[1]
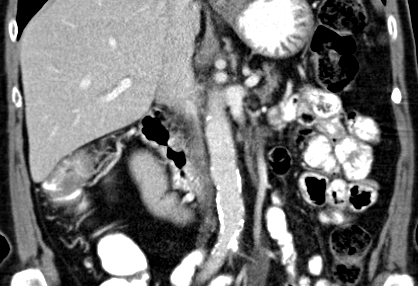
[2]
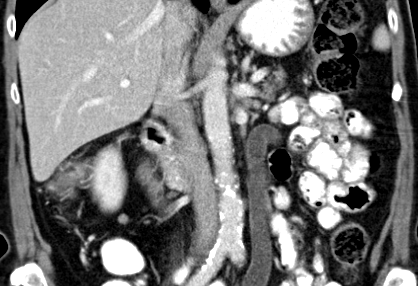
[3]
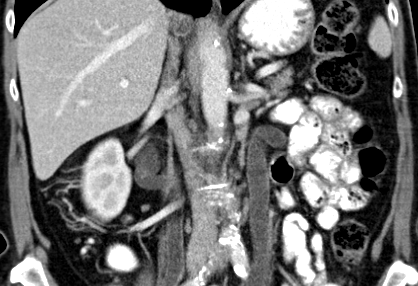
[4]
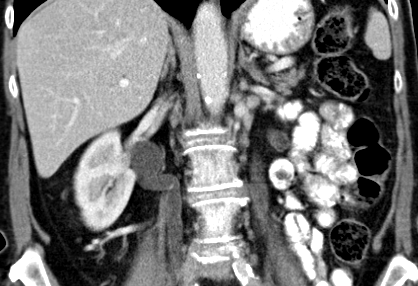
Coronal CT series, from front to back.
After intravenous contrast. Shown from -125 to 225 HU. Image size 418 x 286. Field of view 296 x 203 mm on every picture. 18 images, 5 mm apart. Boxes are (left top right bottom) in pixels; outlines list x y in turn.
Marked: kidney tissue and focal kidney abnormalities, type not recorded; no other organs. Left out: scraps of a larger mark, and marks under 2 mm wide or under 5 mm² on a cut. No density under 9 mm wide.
The right kidney comes into view on image 2. No abnormality is marked on images 1 to 4.
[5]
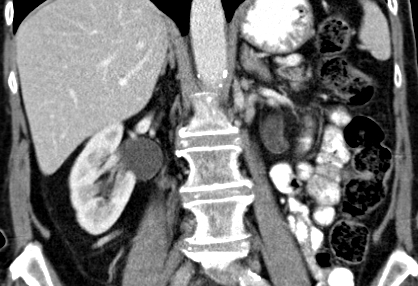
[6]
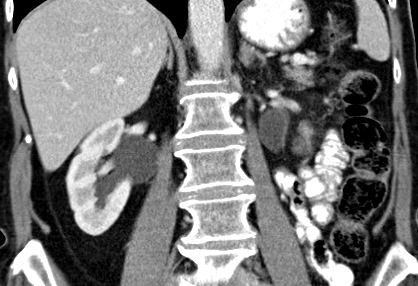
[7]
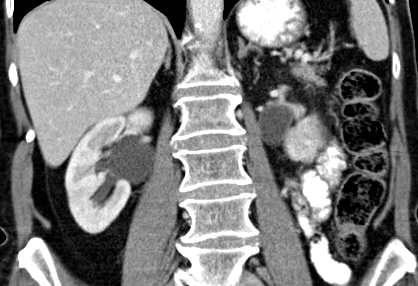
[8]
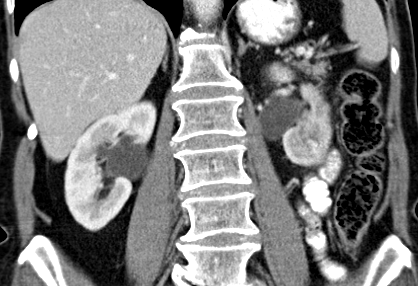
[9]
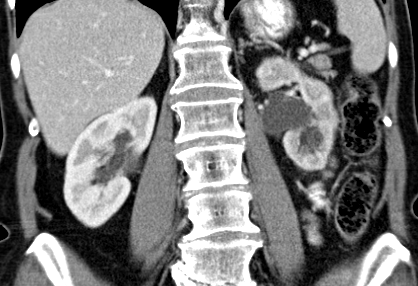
The left kidney comes into view on image 7. Image 5: right kidney (68 119 137 237). Images 5 to 9: no abnormality recorded.
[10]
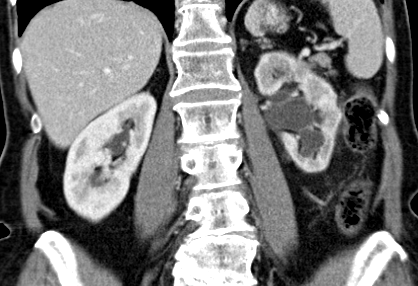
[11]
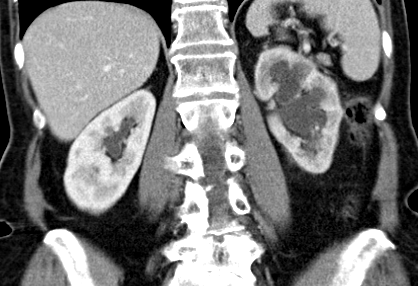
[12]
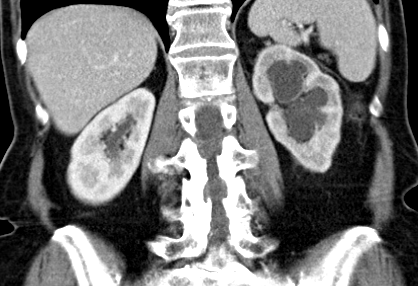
On image 10, right kidney (61 90 159 223) and left kidney (253 50 345 176). The right kidney has an abnormality of 7 x 6 mm, at the junction of the mid portion and upper pole, on image 11 at (103 125 115 135).
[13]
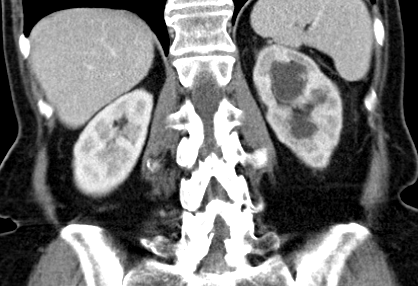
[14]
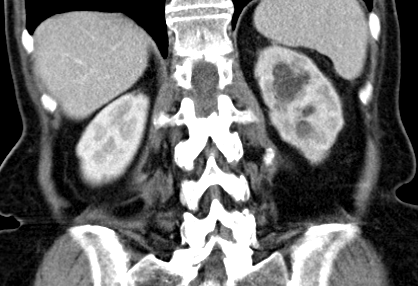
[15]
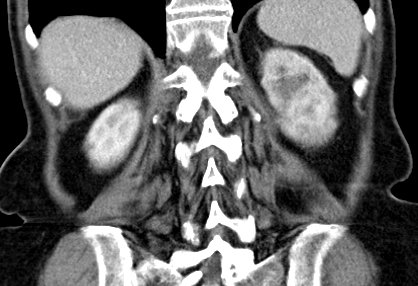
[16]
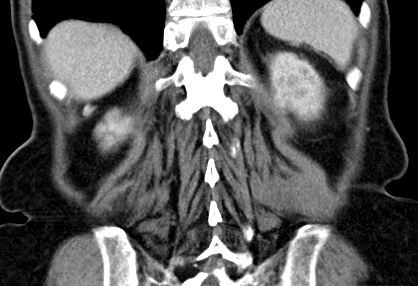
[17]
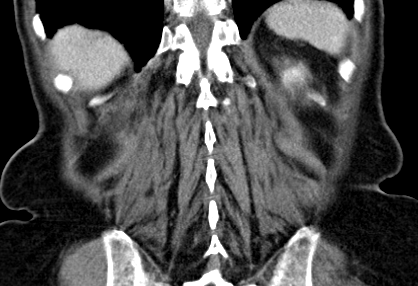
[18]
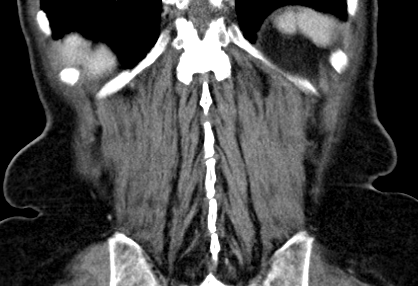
Image 16: right kidney (94 108 131 147) and left kidney (268 50 326 122). The right kidney ends on image 16. The left kidney ends on image 17.
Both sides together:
Right kidney: about 11.5 cm long, about 160 mL of kidney tissue, one marked abnormality seen on these images.
Left kidney: about 10 cm long, about 110 mL of kidney tissue, no marked abnormalities.